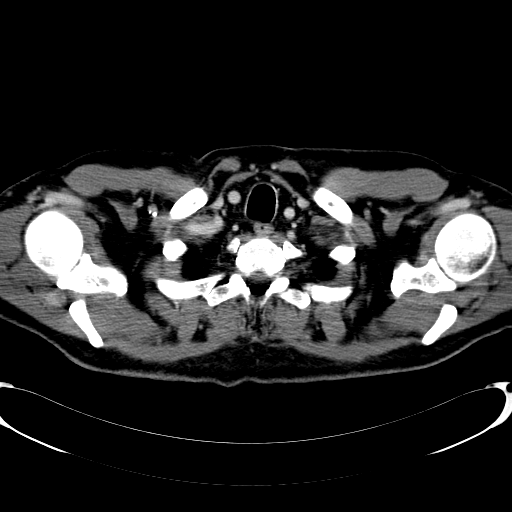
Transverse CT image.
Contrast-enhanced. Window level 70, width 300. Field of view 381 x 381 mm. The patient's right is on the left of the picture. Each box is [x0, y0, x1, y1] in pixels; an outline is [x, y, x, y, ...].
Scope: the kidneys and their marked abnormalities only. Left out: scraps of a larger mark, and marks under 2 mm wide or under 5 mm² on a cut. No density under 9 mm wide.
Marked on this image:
The slice lies above the level of the kidneys, by about 23 cm; no kidney tissue is cut.